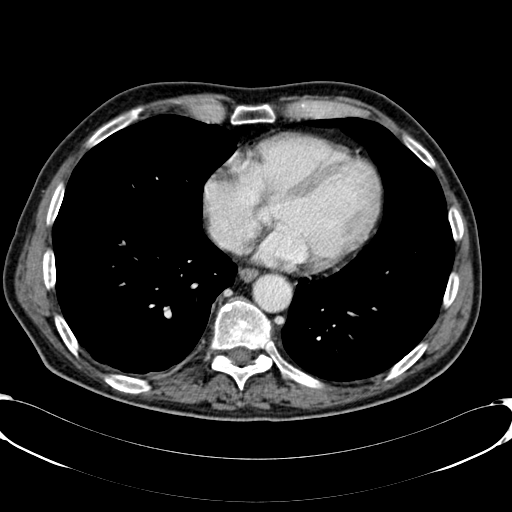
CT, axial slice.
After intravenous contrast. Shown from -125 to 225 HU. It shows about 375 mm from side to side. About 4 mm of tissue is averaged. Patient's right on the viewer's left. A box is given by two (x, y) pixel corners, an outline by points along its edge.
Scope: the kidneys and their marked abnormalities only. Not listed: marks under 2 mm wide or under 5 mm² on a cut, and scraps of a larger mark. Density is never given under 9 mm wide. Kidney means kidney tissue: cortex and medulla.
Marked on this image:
This slice is roughly 9 cm above the level of the kidneys and shows no kidney.